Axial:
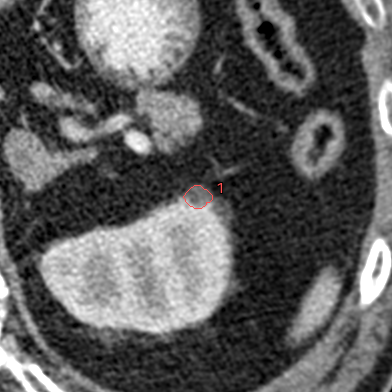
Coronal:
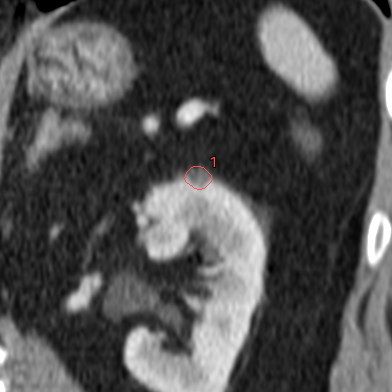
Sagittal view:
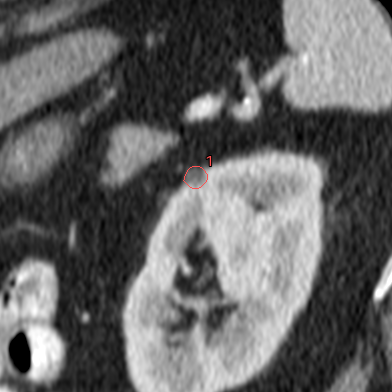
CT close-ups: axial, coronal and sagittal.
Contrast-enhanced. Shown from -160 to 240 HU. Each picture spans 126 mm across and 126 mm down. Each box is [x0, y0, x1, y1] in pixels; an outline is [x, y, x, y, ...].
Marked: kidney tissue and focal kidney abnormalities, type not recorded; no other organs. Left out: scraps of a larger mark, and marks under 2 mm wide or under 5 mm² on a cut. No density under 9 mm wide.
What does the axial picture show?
Left kidney tissue: [37, 193, 235, 337], cut through its upper pole.
1. 0.8 x 0.6 cm focal abnormality of the left kidney, anterolateral part.
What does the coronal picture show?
The left renal parenchyma is at [121, 174, 271, 391].
1. 0.8 x 0.6 cm focal abnormality of the left kidney.
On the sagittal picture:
Left kidney tissue: [119, 151, 326, 391].
1. Focal abnormality of the left kidney, anterior part, 0.7 x 0.6 cm.
The focal abnormality at [183, 185, 213, 209] (axial), [184, 166, 213, 190] (coronal) and [183, 166, 208, 189] (sagittal) is one and the same: left kidney, anterolateral part, at the junction of the interpolar region and upper pole, 8 x 7 x 6 mm (transverse x AP x craniocaudal).